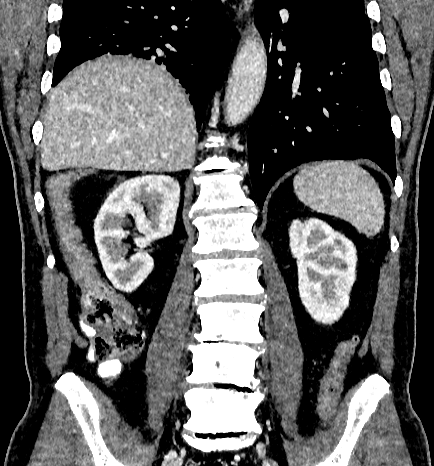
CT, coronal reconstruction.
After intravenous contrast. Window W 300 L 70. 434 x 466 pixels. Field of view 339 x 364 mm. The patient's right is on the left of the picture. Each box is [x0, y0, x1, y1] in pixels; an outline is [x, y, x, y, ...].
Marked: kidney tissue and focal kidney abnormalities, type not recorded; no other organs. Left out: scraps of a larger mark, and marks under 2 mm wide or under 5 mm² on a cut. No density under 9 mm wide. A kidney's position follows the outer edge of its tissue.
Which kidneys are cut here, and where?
Right kidney tissue: [92, 172, 183, 294]. Left kidney [286, 216, 361, 324].
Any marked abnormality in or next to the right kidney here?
No. No focal lesion is recorded in the right kidney on this cut.
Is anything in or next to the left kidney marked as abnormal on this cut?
No. No focal abnormality is marked in the left kidney on this image.